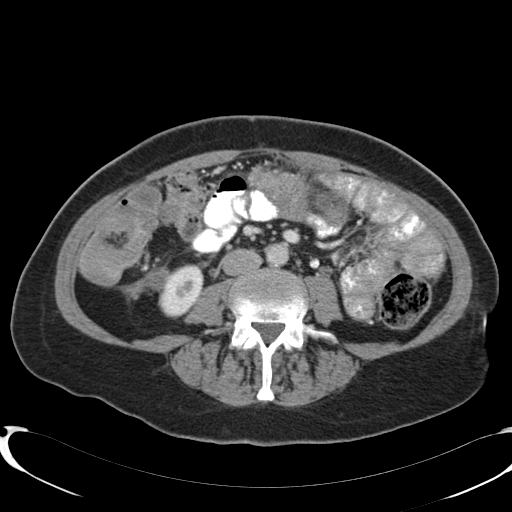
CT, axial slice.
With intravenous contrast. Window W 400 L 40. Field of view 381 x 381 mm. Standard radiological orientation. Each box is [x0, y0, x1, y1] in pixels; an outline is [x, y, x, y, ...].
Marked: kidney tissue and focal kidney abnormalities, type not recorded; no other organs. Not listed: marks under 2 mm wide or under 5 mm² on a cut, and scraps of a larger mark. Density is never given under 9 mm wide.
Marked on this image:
Right kidney tissue: [158, 263, 205, 319], at the level of its lower pole. No left kidney on this image.
The right kidney shows no marked focal lesion here.